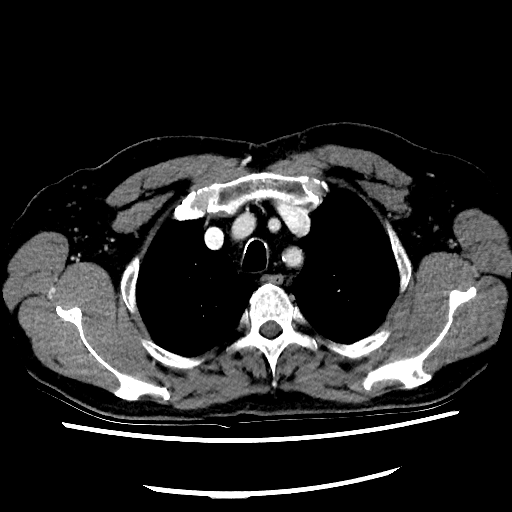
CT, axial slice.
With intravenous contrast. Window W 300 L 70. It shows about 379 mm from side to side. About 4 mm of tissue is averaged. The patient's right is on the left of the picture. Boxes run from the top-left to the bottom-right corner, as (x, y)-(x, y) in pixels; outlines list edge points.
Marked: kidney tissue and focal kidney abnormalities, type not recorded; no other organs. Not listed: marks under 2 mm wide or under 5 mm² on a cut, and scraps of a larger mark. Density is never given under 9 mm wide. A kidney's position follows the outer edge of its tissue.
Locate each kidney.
The slice lies above the level of the kidneys, by roughly 24 cm; no kidney tissue is cut.
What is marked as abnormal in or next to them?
None.